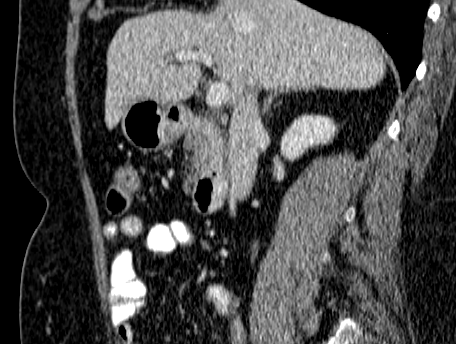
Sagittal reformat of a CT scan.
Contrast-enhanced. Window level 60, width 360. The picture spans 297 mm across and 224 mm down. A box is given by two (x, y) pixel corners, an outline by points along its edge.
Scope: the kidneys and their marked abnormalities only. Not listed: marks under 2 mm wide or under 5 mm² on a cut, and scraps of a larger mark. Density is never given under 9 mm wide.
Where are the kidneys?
Right kidney tissue: outline (300, 115) (327, 115) (333, 121) (336, 127) (336, 134) (329, 143) (309, 148) (307, 152) (299, 159) (295, 161) (288, 161) (287, 158) (281, 152) (282, 139) (288, 127).
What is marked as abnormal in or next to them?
The right kidney shows no marked focal lesion here.